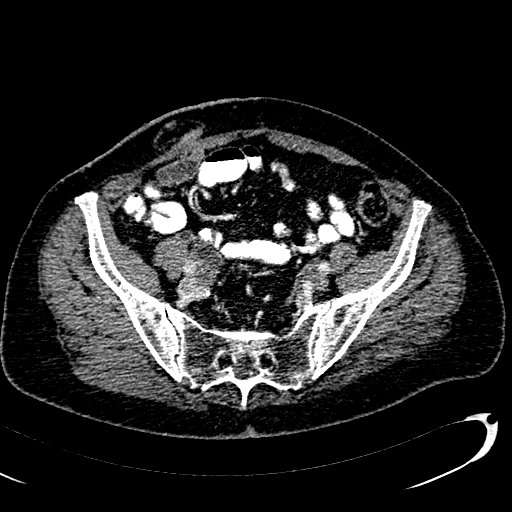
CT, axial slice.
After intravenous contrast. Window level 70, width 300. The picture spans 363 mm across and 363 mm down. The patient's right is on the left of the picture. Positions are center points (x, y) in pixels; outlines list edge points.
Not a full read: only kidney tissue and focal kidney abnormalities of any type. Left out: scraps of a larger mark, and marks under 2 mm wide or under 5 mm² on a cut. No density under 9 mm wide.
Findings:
The slice lies below the level of the kidneys, by roughly 6 cm; no kidney tissue is cut.